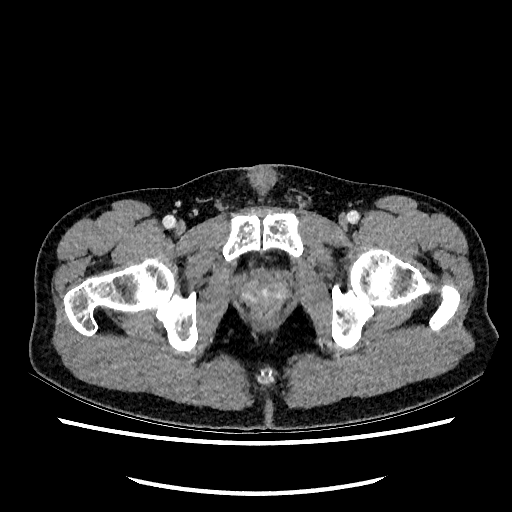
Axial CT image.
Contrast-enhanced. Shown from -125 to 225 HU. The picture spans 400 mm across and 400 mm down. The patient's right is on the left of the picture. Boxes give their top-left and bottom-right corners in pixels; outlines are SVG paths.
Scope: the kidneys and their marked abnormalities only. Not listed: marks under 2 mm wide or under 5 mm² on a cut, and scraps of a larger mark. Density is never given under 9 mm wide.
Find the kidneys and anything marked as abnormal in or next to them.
No kidney is on this slice, which lies about 20 cm below the level of the kidneys.